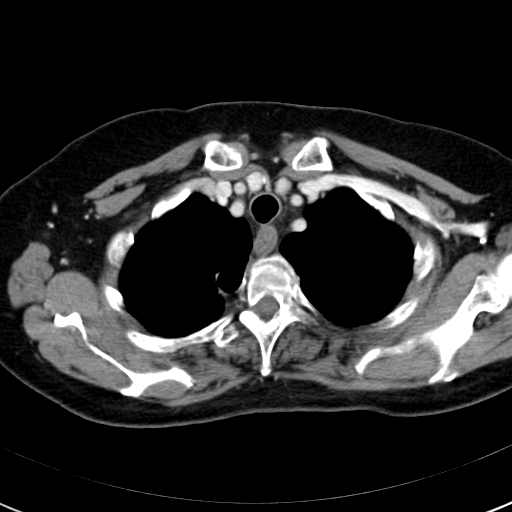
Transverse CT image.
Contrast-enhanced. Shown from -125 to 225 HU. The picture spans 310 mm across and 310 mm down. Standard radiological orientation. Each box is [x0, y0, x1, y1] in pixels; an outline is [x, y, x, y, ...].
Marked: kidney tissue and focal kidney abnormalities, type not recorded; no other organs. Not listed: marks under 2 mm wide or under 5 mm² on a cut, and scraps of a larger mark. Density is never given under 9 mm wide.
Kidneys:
The slice lies above the level of the kidneys, by about 21 cm; no kidney tissue is cut.